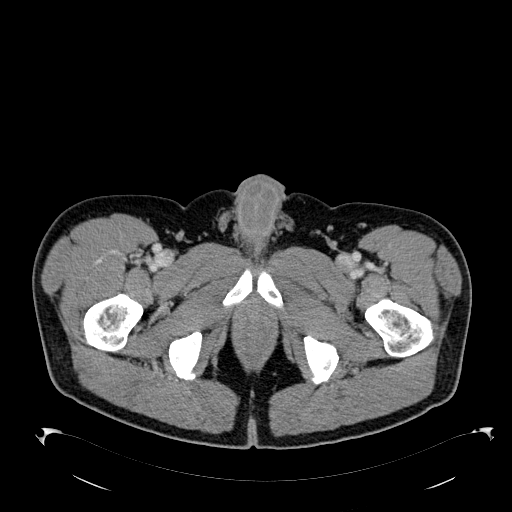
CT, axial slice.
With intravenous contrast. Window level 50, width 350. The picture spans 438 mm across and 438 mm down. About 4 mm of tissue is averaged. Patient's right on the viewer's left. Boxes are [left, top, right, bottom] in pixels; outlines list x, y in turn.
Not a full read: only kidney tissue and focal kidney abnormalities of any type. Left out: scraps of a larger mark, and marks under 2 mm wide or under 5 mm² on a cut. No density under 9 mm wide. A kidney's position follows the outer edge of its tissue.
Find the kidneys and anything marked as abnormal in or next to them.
No kidney is on this slice, which lies roughly 21 cm below the level of the kidneys.